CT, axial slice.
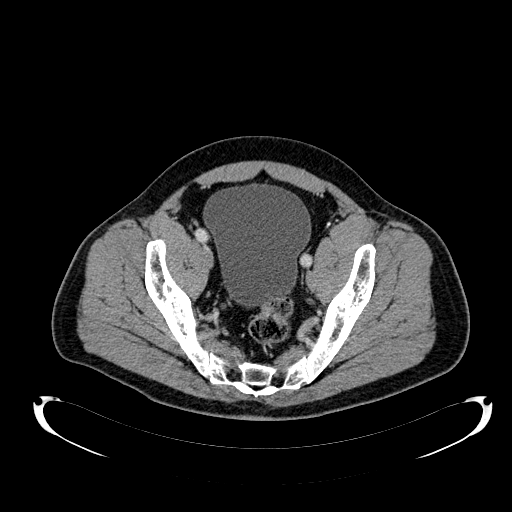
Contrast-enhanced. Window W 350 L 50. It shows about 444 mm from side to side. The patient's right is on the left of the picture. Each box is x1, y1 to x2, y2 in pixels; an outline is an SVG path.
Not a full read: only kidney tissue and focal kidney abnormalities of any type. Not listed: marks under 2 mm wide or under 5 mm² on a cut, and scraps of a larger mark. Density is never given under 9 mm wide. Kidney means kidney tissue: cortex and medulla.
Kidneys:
The slice lies below the level of the kidneys, by roughly 12 cm; no kidney tissue is cut.